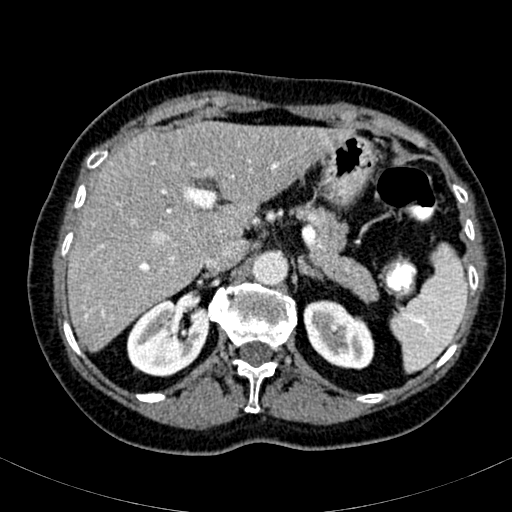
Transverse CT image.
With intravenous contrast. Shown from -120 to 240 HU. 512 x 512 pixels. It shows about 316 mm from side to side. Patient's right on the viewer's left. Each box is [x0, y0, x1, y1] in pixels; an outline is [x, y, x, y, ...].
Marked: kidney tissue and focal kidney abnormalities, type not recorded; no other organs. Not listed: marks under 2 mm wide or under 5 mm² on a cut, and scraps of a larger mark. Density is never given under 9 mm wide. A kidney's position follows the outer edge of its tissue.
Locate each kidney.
Right kidney [125, 299, 210, 379], at the level of its mid portion. Left kidney tissue: [303, 299, 375, 371]; the slice crosses its upper pole.
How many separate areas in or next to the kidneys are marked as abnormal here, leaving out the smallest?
None to list on this cut.
No focal abnormality is recorded in the left kidney on this cut.